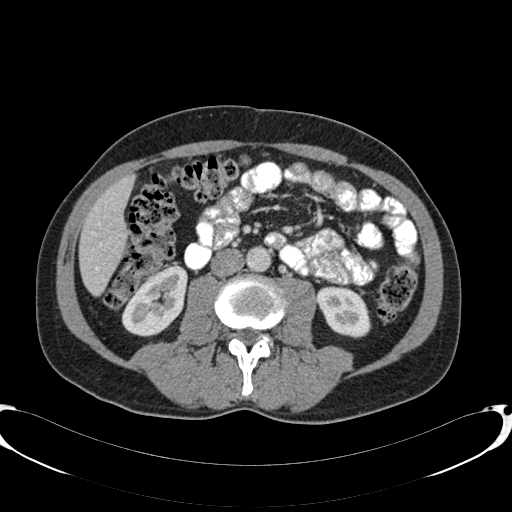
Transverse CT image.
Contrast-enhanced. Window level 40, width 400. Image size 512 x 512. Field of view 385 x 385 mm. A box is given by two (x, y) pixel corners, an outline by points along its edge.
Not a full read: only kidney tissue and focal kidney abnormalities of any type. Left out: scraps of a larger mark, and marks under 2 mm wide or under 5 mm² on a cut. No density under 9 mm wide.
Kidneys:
Right kidney tissue: (121, 265)-(189, 338); the slice crosses its lower third. The left renal parenchyma is at (315, 285)-(373, 340), at the level of its lower third.
No focal abnormality is recorded in either kidney on this cut.